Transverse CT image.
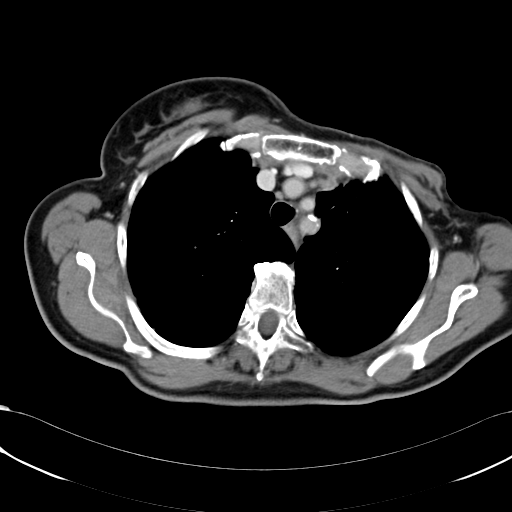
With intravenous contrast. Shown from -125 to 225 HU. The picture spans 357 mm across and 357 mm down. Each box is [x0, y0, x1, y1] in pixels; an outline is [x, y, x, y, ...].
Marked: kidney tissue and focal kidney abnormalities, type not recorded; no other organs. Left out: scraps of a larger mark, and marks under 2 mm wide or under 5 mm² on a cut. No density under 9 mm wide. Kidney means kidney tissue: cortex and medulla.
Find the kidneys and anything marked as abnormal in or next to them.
The slice lies above the level of the kidneys, by roughly 23 cm; no kidney tissue is cut.